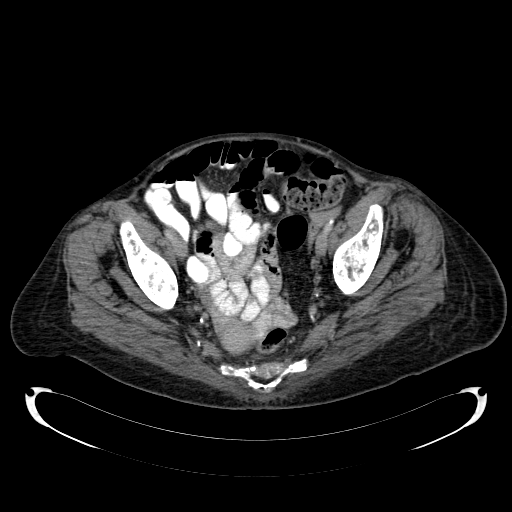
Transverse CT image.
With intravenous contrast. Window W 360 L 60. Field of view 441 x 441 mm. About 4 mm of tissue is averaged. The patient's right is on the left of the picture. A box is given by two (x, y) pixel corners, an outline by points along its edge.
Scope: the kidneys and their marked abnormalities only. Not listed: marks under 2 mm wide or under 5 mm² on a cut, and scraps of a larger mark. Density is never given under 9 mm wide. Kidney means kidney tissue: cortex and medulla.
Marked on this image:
The slice lies below the level of the kidneys, by roughly 7 cm; no kidney tissue is cut.